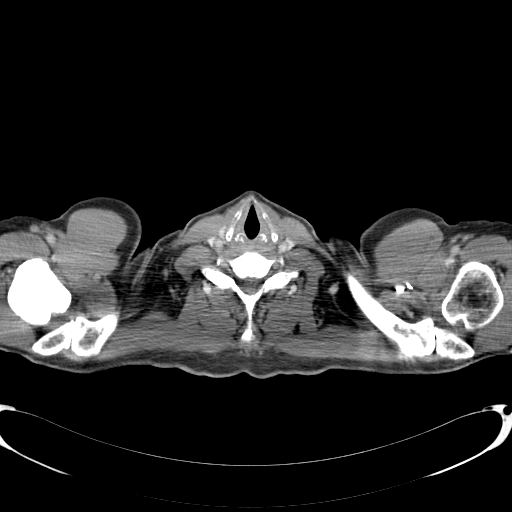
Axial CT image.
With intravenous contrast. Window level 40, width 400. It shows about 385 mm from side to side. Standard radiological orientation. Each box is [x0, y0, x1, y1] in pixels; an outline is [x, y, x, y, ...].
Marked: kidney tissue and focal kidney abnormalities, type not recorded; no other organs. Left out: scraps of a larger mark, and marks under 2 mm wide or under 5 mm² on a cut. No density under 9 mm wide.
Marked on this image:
This slice is roughly 34 cm above the level of the kidneys and shows no kidney.